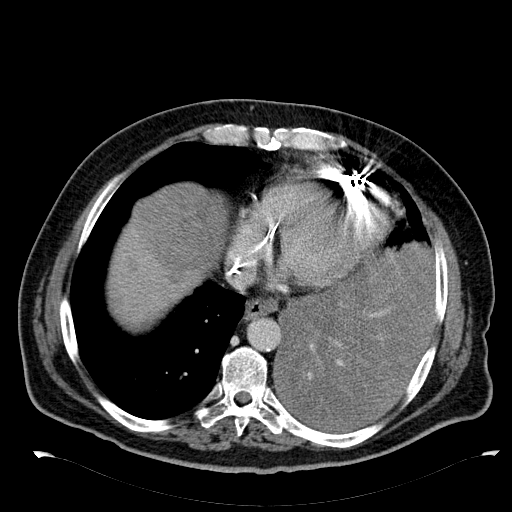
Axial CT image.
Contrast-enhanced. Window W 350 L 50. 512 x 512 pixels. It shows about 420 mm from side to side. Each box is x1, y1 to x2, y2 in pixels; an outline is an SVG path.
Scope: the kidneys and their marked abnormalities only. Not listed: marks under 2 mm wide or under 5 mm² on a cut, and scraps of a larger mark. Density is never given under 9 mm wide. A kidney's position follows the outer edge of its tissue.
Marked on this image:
This slice is roughly 10 cm above the level of the kidneys and shows no kidney.